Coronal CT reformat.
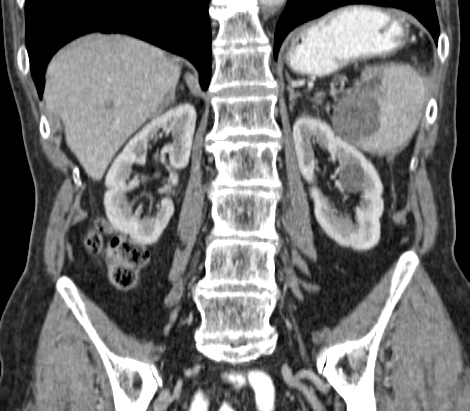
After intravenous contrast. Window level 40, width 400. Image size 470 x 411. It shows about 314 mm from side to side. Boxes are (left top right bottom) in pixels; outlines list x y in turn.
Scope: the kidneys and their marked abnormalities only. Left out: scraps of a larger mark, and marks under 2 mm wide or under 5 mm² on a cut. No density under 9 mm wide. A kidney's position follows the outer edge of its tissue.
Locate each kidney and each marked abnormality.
The right renal parenchyma is at (102 104 198 249). Left kidney tissue: (291 115 386 253).
Lesion of the left kidney, middle third, 22 by 17 mm, at (340 161 366 192); about 20 HU inside, lower than the kidney tissue beside it (about 100 HU).
The right kidney shows no marked lesion here.